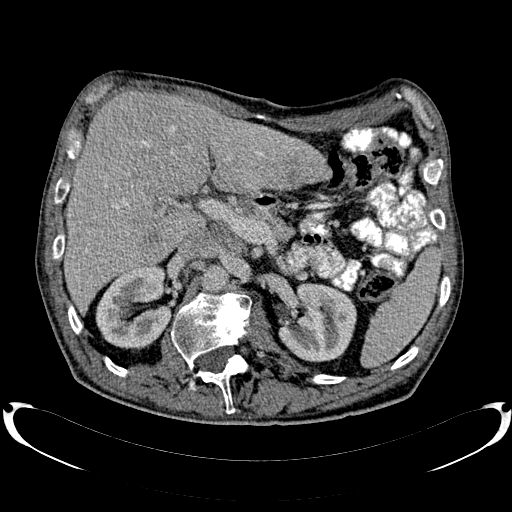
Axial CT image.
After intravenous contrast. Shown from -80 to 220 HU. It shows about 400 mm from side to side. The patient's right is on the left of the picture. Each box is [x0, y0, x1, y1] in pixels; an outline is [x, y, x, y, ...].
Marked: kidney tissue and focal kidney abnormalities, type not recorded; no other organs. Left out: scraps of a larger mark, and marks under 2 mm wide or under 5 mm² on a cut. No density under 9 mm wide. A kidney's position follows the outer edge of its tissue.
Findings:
Right kidney [94, 263, 172, 350]. Left kidney tissue: [277, 282, 359, 364], cut through its middle third.
No focal abnormality is marked in either kidney on this image.